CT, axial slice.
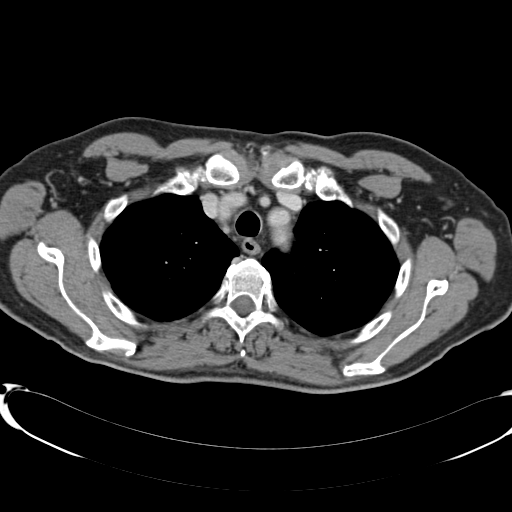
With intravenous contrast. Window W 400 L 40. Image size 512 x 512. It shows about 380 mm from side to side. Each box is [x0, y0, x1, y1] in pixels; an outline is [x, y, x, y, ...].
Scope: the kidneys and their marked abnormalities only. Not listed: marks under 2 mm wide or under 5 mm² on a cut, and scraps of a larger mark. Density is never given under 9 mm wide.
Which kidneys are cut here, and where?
This slice is about 27 cm above the level of the kidney and shows no kidney.
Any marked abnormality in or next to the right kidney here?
No.
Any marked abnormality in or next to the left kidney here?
No.